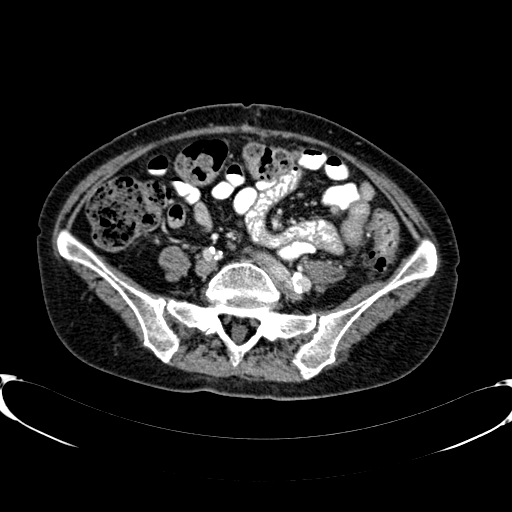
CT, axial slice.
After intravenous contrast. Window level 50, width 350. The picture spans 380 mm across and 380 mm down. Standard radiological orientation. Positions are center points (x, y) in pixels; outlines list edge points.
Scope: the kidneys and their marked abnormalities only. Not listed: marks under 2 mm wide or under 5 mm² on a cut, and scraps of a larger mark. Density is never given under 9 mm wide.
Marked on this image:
The slice lies below the level of the kidney, by less than 3 cm; no kidney tissue is cut.